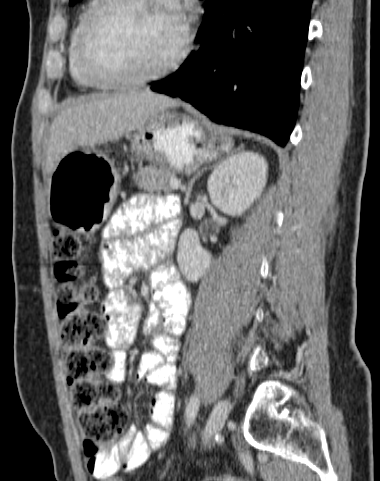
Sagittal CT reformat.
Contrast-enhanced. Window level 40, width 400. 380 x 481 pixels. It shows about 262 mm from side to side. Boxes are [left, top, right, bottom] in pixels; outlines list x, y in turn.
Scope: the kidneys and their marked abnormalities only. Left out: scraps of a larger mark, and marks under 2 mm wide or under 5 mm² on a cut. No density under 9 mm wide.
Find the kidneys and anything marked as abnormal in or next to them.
Left kidney tissue: in two parts, outline [187, 228, 194, 231, 197, 235, 202, 248, 206, 252, 210, 253, 207, 262, 207, 267, 205, 269, 205, 273, 197, 281, 186, 281, 185, 275, 178, 267, 180, 262, 177, 255, 180, 251, 179, 241, 185, 229] and outline [241, 152, 257, 152, 262, 155, 261, 157, 265, 160, 265, 164, 267, 166, 267, 171, 264, 177, 265, 182, 261, 188, 261, 191, 257, 193, 260, 197, 255, 200, 251, 200, 249, 202, 250, 204, 247, 206, 244, 213, 241, 213, 239, 215, 227, 215, 213, 204, 210, 193, 208, 191, 208, 183, 209, 179, 215, 170, 222, 163, 227, 159, 231, 159].
No focal abnormality is marked in the left kidney on this image.